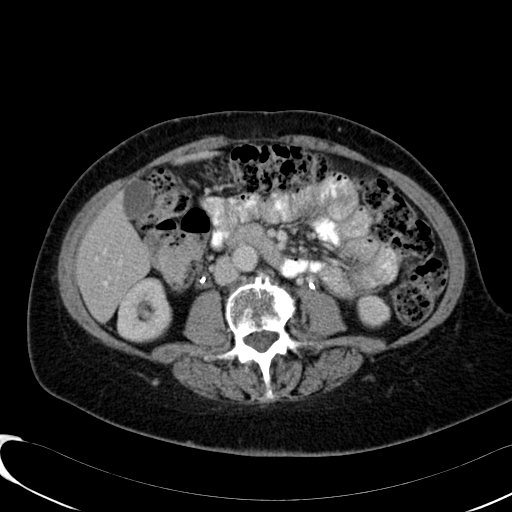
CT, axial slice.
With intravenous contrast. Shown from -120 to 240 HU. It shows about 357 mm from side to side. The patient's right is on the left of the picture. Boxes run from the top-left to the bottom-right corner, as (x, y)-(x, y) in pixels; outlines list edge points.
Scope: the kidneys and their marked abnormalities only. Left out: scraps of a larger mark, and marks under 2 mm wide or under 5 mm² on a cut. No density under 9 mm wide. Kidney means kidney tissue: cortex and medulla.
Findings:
The right renal parenchyma is at (115, 275)-(173, 343); the slice crosses its lower third. The left renal parenchyma is at (357, 294)-(393, 329), at the level of its lower third.
No abnormality is recorded in either kidney on this cut.